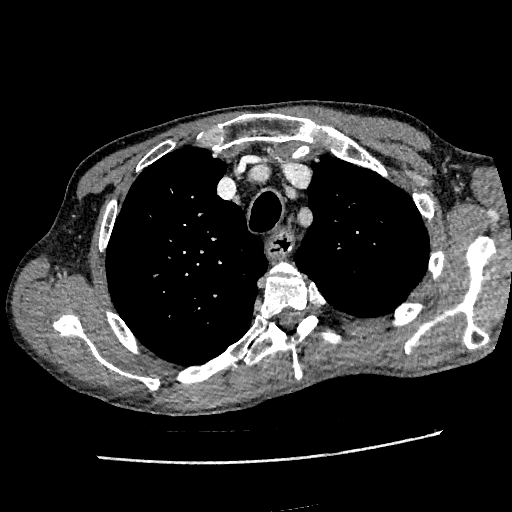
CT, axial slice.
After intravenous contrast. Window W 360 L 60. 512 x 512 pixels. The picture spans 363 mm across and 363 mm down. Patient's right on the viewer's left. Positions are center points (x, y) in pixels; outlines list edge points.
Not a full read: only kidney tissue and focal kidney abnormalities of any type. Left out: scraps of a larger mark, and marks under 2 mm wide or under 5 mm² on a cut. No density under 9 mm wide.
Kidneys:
No kidney is on this slice, which lies roughly 17 cm above the level of the kidneys.